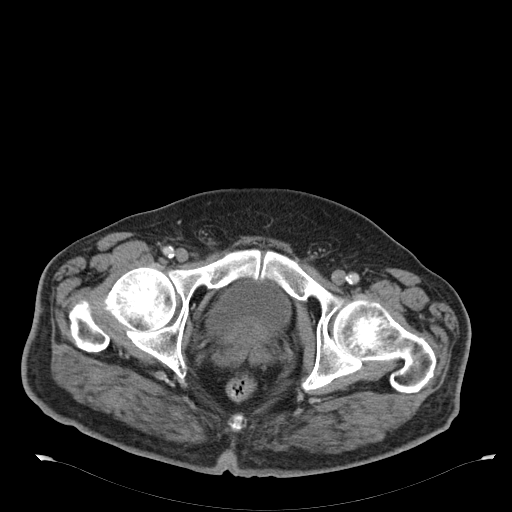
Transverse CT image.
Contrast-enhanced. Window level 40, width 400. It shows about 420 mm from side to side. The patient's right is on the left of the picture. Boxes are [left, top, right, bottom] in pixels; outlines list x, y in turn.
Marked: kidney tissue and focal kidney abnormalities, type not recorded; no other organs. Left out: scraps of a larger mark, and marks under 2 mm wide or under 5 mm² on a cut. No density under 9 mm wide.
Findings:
This slice is roughly 20 cm below the level of the kidneys and shows no kidney.